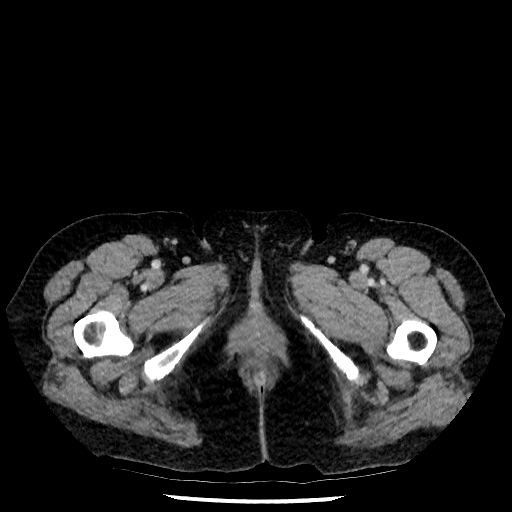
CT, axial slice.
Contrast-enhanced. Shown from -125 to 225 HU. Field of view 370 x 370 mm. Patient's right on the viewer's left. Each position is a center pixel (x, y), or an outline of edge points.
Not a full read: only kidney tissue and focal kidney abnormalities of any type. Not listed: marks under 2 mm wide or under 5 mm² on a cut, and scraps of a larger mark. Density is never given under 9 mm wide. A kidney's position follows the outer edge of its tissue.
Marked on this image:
The slice lies below the level of the kidneys, by about 21 cm; no kidney tissue is cut.